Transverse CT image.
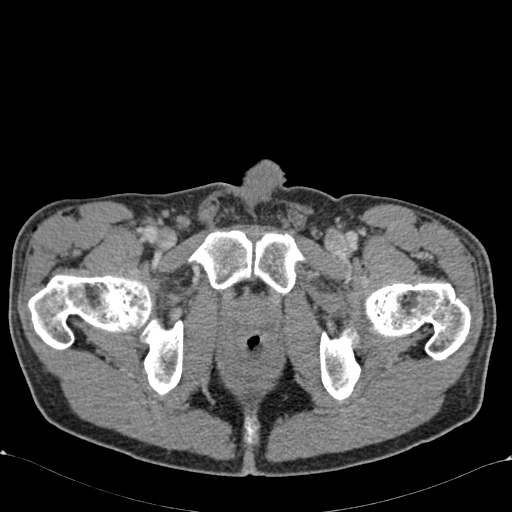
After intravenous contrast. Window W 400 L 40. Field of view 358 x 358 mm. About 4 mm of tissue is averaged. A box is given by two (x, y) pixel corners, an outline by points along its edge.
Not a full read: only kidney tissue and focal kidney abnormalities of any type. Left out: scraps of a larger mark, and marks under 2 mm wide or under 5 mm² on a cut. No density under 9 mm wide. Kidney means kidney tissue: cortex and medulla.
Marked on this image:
The slice lies below the level of the kidney, by about 19 cm; no kidney tissue is cut.